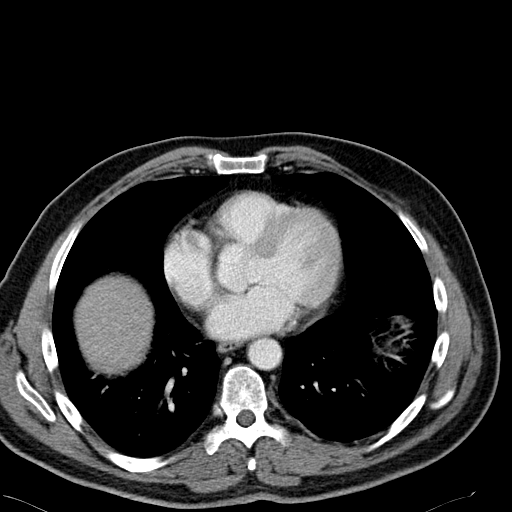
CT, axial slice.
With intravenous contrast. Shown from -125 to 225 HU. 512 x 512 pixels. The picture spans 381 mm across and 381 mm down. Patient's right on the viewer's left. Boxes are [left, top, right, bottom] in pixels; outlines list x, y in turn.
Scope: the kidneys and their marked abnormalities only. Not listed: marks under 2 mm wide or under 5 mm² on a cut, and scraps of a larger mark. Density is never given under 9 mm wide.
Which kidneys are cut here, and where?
This slice is about 10 cm above the level of the kidneys and shows no kidney.
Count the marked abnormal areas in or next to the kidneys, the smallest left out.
None.